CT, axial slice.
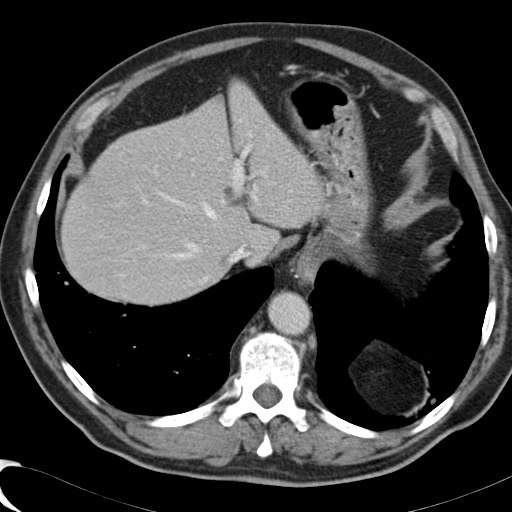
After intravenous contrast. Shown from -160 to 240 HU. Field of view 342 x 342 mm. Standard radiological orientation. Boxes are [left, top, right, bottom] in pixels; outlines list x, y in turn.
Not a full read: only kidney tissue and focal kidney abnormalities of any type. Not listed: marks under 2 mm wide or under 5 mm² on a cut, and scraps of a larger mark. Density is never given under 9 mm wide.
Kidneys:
No kidney is on this slice, which lies about 4 cm above the level of the kidneys.